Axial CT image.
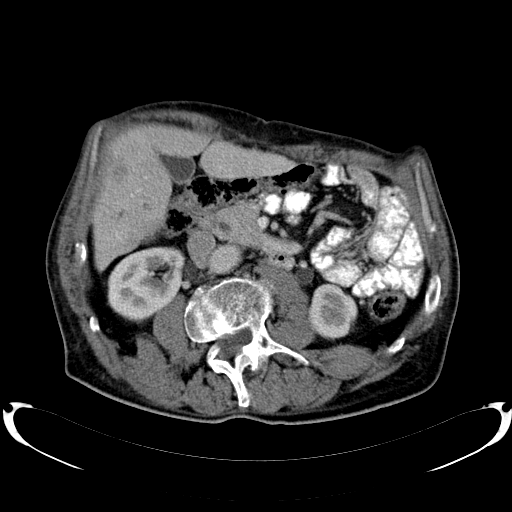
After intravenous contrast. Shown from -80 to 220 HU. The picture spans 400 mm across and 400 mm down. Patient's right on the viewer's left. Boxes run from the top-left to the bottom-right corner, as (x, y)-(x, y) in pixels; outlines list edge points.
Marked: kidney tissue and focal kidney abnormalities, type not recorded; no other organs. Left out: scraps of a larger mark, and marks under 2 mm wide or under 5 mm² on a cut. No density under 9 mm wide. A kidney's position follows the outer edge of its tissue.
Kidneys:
Right kidney (106, 245)-(186, 322). The left renal parenchyma is at (309, 282)-(359, 340), cut through its lower pole.
No focal abnormality is marked in either kidney on this image.